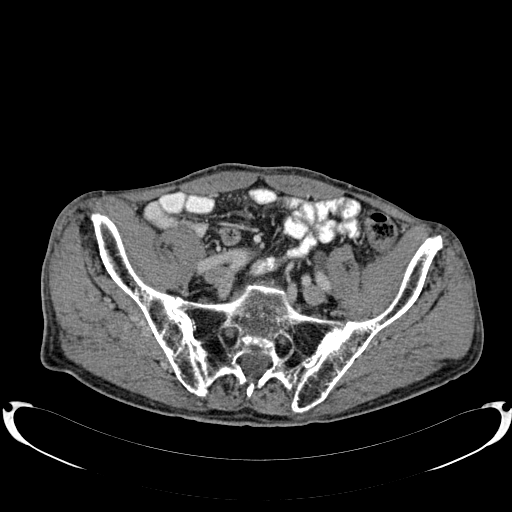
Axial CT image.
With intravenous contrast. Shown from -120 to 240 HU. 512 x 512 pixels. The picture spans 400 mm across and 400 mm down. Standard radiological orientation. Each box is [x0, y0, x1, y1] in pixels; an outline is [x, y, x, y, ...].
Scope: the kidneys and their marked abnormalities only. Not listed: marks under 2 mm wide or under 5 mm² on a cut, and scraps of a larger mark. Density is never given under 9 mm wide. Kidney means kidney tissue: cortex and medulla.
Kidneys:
This slice is roughly 7 cm below the level of the kidneys and shows no kidney.